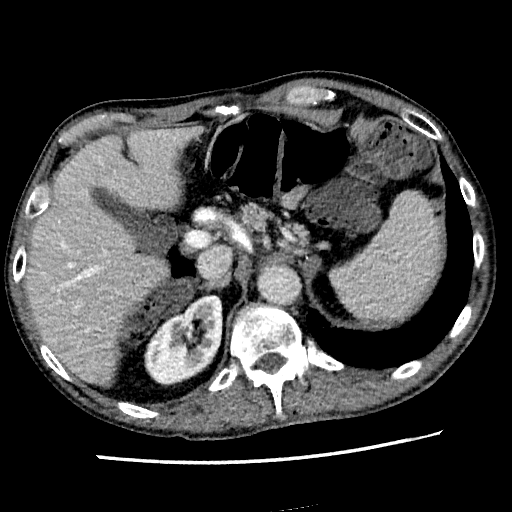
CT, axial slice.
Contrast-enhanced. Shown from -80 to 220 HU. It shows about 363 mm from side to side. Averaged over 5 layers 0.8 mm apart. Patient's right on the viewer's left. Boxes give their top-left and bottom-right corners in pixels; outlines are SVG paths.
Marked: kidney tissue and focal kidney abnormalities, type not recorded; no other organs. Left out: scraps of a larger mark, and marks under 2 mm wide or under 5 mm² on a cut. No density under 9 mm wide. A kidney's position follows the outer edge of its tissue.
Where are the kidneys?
The right renal parenchyma is at x1=143 y1=294 x2=224 y2=387. No left kidney on this image.
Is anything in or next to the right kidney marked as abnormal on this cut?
No. No focal abnormality is recorded in the right kidney on this cut.
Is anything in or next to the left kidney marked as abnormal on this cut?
No.